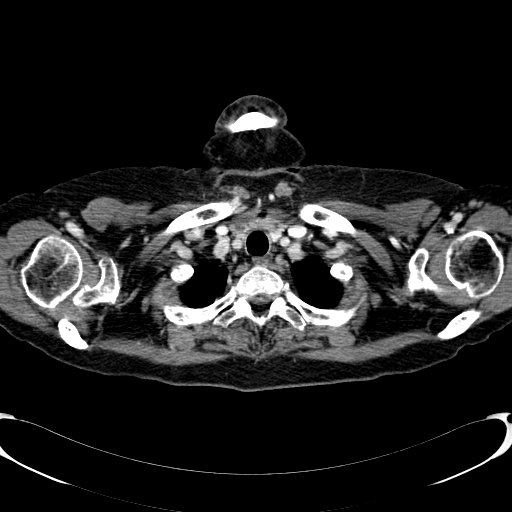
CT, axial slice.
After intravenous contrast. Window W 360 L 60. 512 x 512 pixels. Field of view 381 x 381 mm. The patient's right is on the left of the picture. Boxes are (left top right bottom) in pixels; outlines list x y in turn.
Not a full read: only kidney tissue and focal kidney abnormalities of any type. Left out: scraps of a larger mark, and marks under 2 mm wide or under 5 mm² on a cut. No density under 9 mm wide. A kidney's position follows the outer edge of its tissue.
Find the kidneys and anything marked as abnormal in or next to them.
No kidney is on this slice, which lies about 26 cm above the level of the kidney.